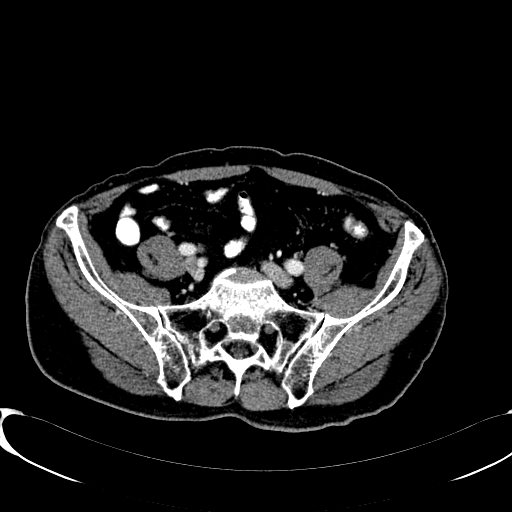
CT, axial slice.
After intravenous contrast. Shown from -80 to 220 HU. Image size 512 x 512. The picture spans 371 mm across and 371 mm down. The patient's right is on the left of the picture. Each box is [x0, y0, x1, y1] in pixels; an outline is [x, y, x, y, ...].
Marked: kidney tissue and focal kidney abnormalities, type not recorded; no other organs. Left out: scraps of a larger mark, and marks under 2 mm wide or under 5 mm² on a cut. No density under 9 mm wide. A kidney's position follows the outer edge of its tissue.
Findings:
This slice is roughly 9 cm below the level of the kidneys and shows no kidney.